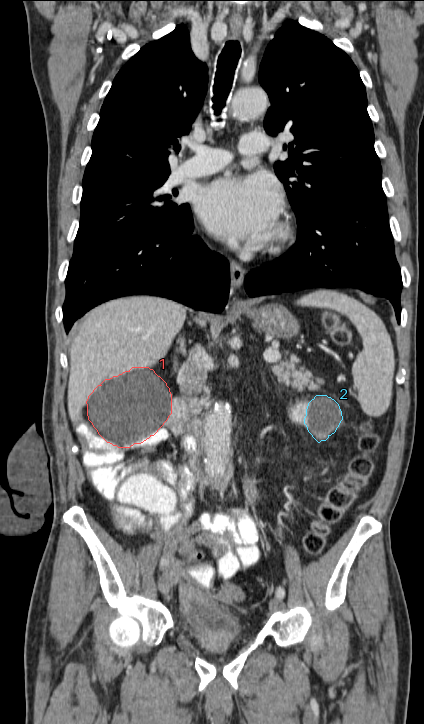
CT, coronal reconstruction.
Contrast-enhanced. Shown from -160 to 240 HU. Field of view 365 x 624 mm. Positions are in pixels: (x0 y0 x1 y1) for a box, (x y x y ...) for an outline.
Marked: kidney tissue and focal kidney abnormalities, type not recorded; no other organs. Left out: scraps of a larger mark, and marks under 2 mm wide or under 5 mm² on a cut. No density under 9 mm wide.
No right kidney tissue is outlined on this cut, only the lesion. Left kidney tissue: outline (299 397 309 397 311 399 311 398 313 399 310 404 310 407 308 411 308 417 306 420 306 423 309 426 311 434 308 434 288 414 287 408 288 404 294 400 299 400 300 399).
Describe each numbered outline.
1. Lesion of the right kidney, 72 by 60 mm, about 15 HU inside.
2. The left kidney has a lesion of 38 by 29 mm, lateral part, about 20 HU inside, hypodense to the adjacent parenchyma (95 HU).